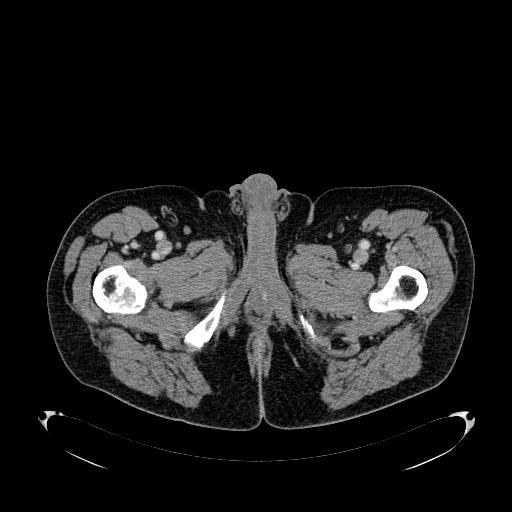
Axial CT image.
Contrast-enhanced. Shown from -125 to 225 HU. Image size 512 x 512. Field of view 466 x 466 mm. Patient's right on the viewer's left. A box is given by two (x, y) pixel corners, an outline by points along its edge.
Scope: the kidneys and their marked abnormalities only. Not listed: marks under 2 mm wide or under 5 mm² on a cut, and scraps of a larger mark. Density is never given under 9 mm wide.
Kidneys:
This slice is roughly 28 cm below the level of the kidneys and shows no kidney.